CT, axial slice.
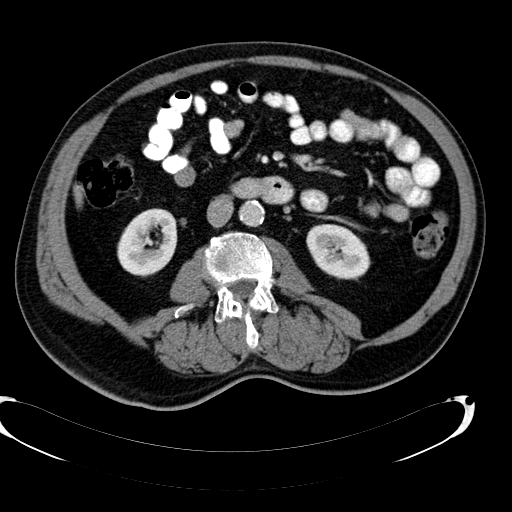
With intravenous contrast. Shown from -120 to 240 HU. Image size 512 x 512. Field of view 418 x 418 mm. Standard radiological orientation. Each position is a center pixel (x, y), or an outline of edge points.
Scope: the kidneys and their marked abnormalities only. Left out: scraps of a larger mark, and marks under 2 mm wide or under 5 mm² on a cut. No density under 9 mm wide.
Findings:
Right kidney tissue: outline (148, 209) (163, 209) (173, 216) (176, 224) (178, 241) (175, 247) (174, 254) (170, 258) (167, 265) (161, 268) (159, 271) (149, 274) (148, 276) (137, 276) (136, 274) (126, 271) (122, 267) (118, 255) (118, 247) (122, 234) (124, 233) (125, 229) (129, 226) (132, 220) (139, 216) (141, 213) (147, 211). Left kidney tissue: outline (322, 224) (338, 225) (348, 229) (363, 241) (367, 253) (370, 257) (370, 266) (363, 276) (350, 279) (338, 278) (332, 276) (331, 274) (328, 274) (317, 266) (314, 258) (311, 255) (309, 248) (307, 247) (306, 239) (307, 234) (312, 228); the slice crosses its lower third.
No focal abnormality is marked in the left kidney on this image.